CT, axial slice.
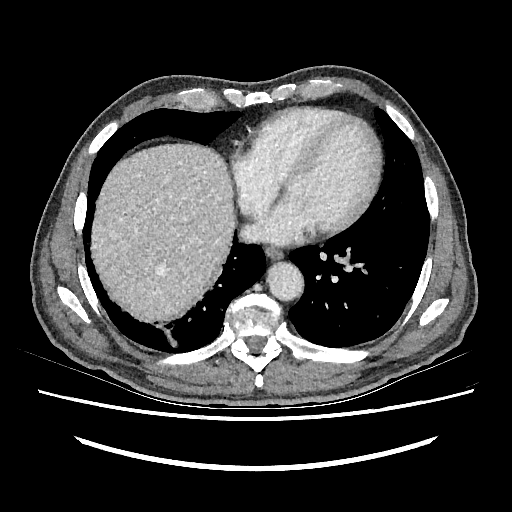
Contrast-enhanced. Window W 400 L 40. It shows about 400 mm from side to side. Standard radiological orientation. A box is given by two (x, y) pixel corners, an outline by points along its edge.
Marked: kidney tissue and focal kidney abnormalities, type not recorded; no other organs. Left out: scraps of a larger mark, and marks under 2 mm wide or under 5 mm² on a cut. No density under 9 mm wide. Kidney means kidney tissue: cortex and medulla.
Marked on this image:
This slice is about 7 cm above the level of the kidneys and shows no kidney.